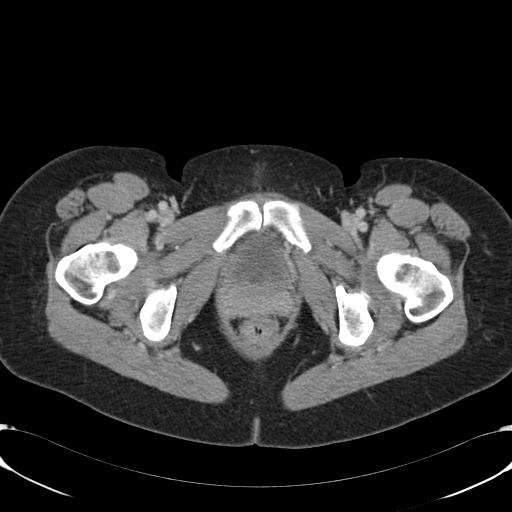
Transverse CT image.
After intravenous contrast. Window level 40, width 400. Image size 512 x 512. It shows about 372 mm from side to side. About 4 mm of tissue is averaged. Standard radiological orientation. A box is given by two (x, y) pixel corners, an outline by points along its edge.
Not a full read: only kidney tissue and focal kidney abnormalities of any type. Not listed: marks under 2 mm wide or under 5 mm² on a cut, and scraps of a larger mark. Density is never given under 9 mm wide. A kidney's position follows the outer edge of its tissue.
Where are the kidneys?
This slice is about 18 cm below the level of the kidneys and shows no kidney.
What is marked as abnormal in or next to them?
None.